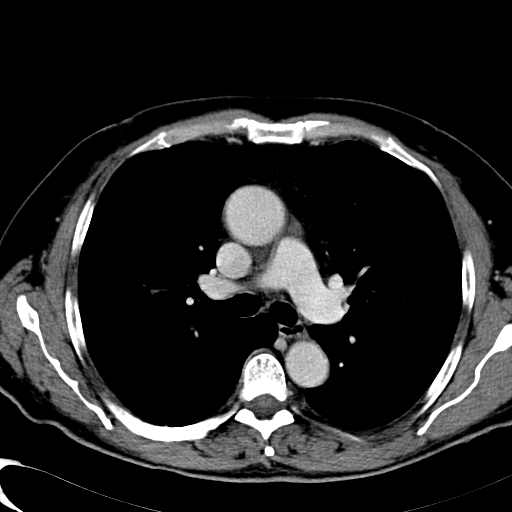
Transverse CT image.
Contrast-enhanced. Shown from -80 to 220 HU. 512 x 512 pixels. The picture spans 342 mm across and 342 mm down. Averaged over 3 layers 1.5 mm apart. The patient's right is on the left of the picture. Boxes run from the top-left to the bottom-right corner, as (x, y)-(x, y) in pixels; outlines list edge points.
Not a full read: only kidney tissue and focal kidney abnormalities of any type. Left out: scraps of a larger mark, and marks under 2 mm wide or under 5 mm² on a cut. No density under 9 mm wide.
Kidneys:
No kidney is on this slice, which lies about 16 cm above the level of the kidneys.